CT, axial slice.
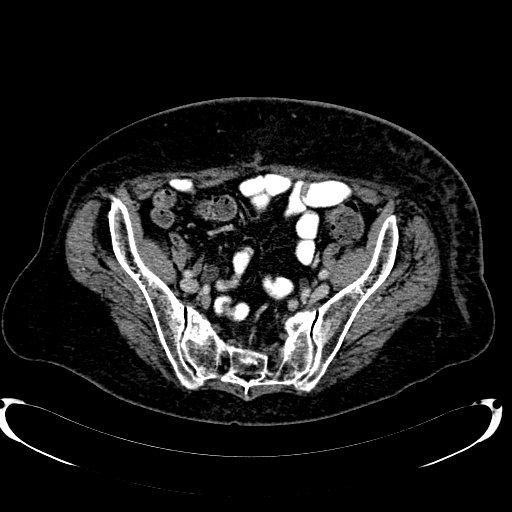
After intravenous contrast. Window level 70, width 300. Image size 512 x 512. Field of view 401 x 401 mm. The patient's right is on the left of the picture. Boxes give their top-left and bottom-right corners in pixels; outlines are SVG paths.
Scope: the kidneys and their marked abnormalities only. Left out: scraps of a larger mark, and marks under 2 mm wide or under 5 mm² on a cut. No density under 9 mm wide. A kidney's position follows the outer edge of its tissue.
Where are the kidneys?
This slice is roughly 7 cm below the level of the kidneys and shows no kidney.
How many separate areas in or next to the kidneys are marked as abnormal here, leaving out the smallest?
None.